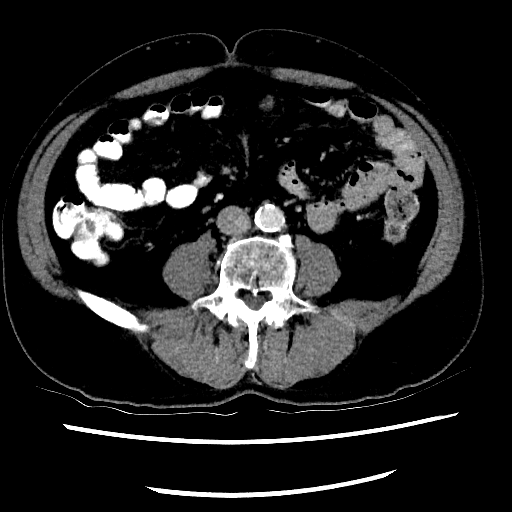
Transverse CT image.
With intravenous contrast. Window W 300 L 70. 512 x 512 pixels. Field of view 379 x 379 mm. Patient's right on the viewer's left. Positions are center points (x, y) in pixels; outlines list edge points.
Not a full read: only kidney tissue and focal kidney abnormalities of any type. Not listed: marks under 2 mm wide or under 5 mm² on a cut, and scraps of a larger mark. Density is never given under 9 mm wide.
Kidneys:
This slice is about 3 cm below the level of the kidneys and shows no kidney.